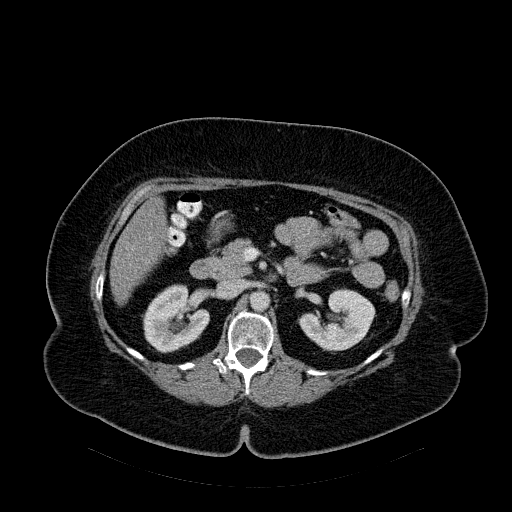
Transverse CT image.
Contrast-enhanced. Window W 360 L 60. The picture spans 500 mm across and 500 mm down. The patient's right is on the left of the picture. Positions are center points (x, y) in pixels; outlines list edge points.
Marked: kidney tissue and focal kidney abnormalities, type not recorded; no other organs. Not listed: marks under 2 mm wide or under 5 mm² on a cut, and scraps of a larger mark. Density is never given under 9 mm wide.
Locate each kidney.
Right kidney tissue: outline (173, 286) (183, 286) (188, 290) (188, 301) (186, 297) (181, 313) (177, 315) (169, 323) (169, 328) (175, 335) (185, 328) (191, 321) (190, 317) (200, 310) (209, 312) (210, 321) (202, 332) (191, 342) (173, 351) (161, 352) (147, 339) (145, 335) (144, 320) (151, 303) (165, 290). Left kidney tissue: outline (340, 290) (349, 290) (355, 292) (356, 294) (359, 294) (360, 296) (368, 300) (374, 306) (375, 316) (371, 323) (369, 331) (362, 340) (349, 349) (327, 350) (318, 345) (305, 333) (301, 327) (300, 321) (303, 316) (313, 315) (319, 319) (320, 325) (323, 327) (328, 324) (339, 324) (340, 326) (342, 325) (344, 323) (343, 317) (345, 317) (346, 315) (340, 311) (335, 312) (329, 305) (329, 297) (331, 294) (338, 292); the slice crosses its interpolar region.
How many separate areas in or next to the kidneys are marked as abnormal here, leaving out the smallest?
None.
No focal abnormality is recorded in either kidney on this cut.